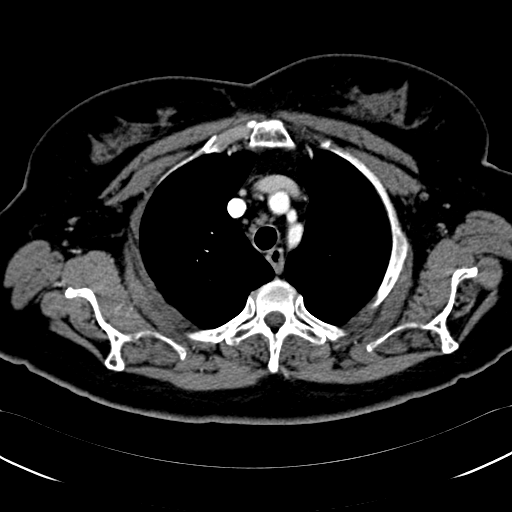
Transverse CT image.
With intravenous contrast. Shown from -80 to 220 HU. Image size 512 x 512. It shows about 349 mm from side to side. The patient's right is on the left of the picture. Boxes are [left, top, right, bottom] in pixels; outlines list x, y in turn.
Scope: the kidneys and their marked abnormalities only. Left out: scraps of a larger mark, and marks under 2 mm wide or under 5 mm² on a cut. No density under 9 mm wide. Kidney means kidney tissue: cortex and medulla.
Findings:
The slice lies above the level of the kidneys, by about 18 cm; no kidney tissue is cut.